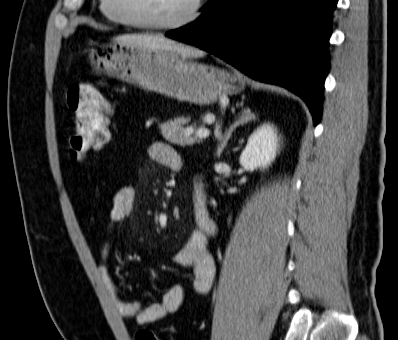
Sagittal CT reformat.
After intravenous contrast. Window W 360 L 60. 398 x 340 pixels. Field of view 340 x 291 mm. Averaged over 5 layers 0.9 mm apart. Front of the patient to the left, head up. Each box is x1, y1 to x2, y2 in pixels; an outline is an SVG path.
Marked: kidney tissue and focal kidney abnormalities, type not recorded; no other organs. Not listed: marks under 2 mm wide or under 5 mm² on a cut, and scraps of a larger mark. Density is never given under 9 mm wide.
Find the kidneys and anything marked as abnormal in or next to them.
The left renal parenchyma is at x1=238 y1=122 x2=281 y2=173.
No focal abnormality is marked in the left kidney on this image.